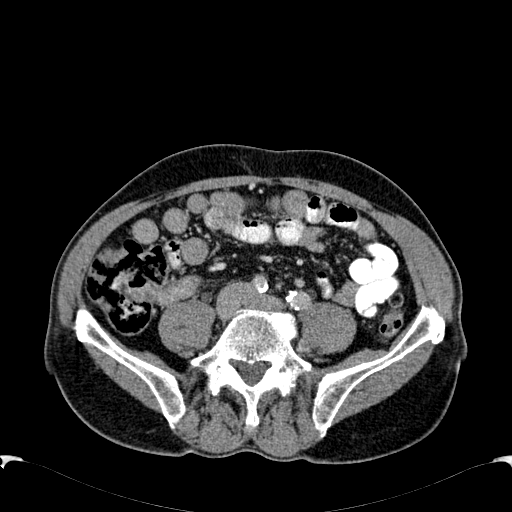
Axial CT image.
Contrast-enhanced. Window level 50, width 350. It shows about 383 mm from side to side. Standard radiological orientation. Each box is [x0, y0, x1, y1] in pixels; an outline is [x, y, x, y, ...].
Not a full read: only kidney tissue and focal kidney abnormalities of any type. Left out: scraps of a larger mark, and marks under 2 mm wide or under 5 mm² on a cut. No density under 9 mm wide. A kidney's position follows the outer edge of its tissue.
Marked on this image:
This slice is about 4 cm below the level of the kidneys and shows no kidney.